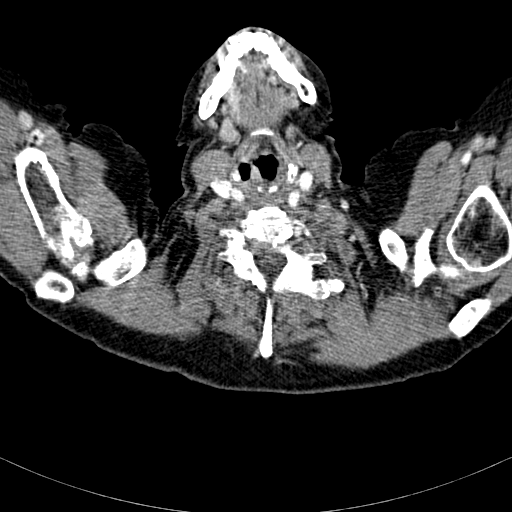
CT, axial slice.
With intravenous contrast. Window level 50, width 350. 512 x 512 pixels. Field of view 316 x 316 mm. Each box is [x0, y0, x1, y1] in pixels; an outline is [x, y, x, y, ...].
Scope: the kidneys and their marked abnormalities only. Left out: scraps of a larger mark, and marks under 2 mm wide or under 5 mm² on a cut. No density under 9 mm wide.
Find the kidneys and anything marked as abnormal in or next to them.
The slice lies above the level of the kidneys, by about 20 cm; no kidney tissue is cut.